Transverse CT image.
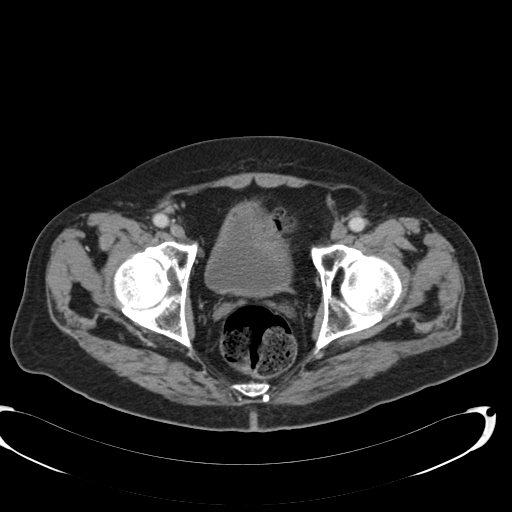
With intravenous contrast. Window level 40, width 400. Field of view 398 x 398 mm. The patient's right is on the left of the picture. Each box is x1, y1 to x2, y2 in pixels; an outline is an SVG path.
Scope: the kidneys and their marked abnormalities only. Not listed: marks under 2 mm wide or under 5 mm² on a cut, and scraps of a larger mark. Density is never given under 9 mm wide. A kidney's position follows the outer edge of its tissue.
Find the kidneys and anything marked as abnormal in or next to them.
The slice lies below the level of the kidneys, by roughly 18 cm; no kidney tissue is cut.